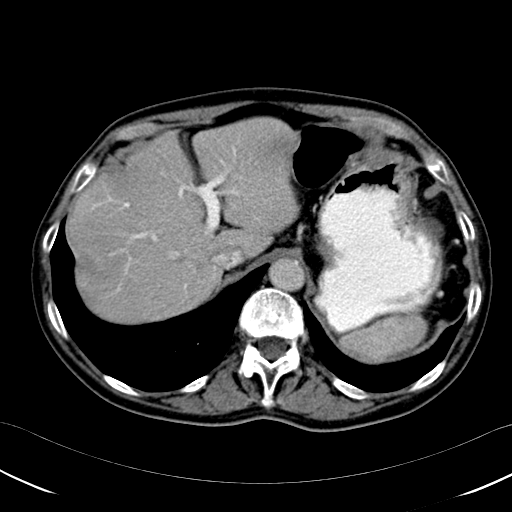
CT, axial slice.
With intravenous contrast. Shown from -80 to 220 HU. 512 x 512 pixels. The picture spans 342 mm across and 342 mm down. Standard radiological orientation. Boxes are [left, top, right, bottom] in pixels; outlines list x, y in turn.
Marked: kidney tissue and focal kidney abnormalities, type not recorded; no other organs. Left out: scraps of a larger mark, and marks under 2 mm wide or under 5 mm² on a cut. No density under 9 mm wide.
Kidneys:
No kidney is on this slice, which lies roughly 3 cm above the level of the kidneys.